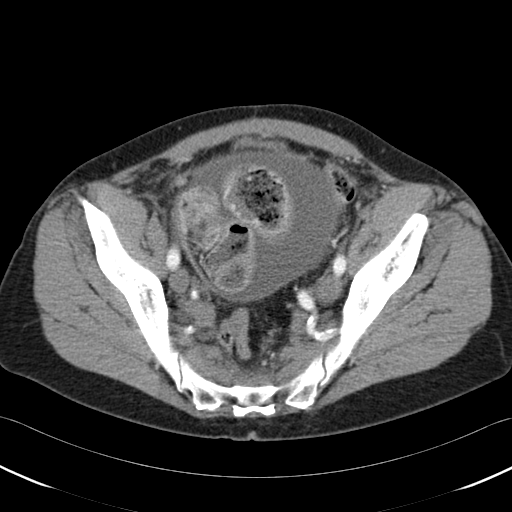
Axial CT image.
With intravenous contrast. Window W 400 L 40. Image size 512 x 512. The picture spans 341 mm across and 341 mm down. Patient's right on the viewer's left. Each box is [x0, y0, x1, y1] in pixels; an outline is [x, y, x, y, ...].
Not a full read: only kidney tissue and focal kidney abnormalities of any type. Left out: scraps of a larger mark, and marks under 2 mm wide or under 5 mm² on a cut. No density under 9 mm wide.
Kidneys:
This slice is roughly 13 cm below the level of the kidneys and shows no kidney.